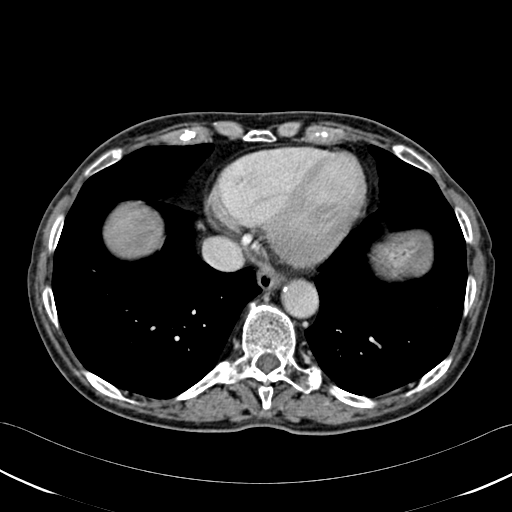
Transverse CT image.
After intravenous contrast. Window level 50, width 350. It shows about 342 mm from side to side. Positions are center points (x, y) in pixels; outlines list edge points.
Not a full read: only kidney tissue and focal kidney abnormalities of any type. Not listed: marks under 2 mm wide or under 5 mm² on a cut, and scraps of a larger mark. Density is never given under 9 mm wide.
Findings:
This slice is about 7 cm above the level of the kidneys and shows no kidney.